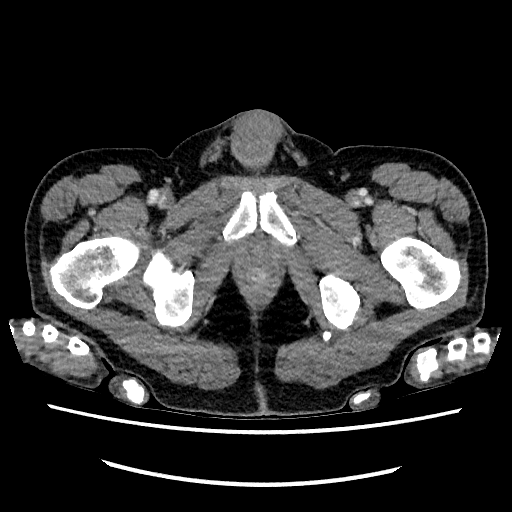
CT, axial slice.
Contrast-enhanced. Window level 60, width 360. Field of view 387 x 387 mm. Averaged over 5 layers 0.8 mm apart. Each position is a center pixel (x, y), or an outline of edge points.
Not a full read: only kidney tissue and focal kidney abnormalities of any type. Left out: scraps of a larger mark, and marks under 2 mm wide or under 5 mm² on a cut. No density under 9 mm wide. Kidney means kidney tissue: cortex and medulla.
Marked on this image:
The slice lies below the level of the kidney, by roughly 21 cm; no kidney tissue is cut.